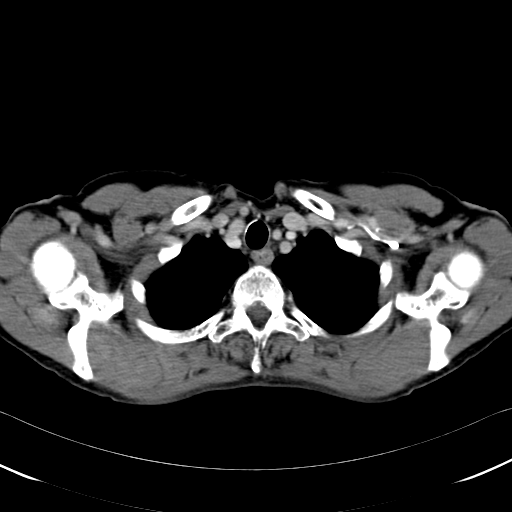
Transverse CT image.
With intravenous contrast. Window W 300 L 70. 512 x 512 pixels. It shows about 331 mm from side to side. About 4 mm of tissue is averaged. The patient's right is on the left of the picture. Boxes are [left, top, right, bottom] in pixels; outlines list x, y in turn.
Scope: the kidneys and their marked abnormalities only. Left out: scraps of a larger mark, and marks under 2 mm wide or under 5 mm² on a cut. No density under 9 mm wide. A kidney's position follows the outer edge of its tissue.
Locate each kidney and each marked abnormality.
This slice is about 23 cm above the level of the kidneys and shows no kidney.